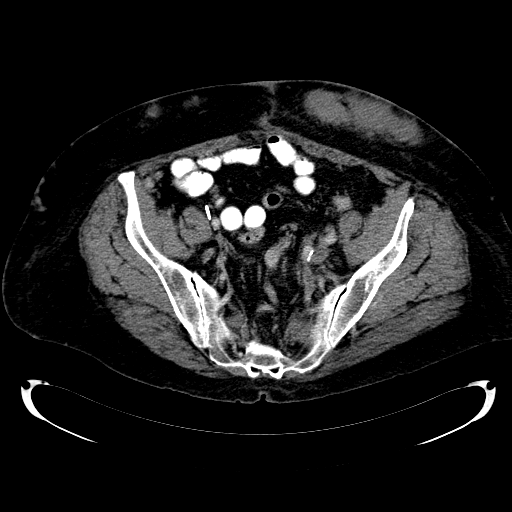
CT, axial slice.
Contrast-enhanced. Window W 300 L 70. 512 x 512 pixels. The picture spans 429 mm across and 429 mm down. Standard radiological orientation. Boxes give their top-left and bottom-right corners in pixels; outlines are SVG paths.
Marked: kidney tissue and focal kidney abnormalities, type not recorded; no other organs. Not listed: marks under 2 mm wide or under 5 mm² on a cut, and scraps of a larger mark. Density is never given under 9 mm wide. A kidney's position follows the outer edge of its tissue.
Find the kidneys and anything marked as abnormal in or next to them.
The slice lies below the level of the kidney, by about 10 cm; no kidney tissue is cut.